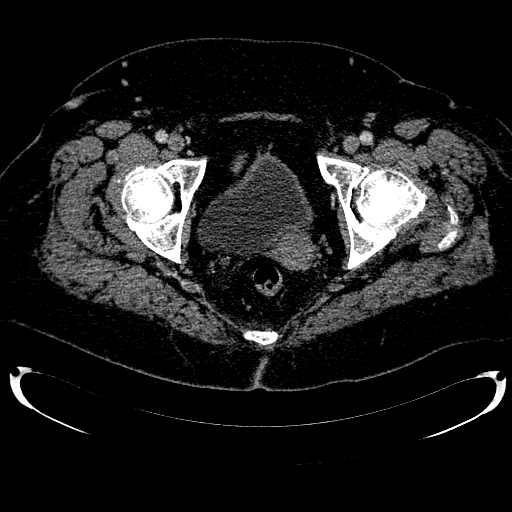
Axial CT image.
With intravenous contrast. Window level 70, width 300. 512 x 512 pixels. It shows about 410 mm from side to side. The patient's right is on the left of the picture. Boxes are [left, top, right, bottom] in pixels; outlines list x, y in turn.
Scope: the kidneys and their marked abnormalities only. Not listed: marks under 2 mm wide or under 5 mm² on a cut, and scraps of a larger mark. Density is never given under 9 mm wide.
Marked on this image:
This slice is about 15 cm below the level of the kidney and shows no kidney.